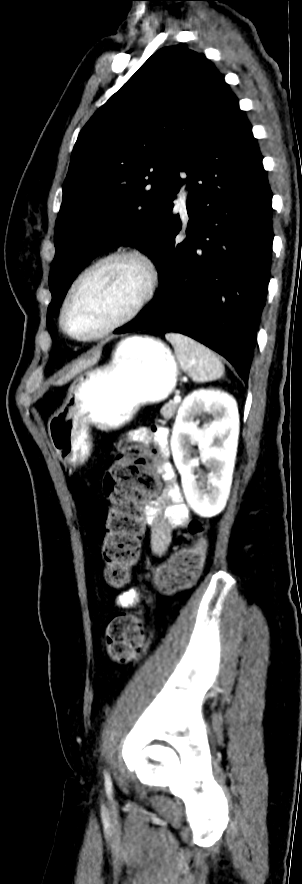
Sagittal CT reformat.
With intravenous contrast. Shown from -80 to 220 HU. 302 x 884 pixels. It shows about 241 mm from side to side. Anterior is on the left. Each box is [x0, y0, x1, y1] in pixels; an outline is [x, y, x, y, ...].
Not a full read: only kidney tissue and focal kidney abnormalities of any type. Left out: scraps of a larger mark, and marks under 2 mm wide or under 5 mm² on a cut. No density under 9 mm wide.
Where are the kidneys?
The left renal parenchyma is at [169, 386, 242, 520].
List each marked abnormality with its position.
No focal abnormality is marked in the left kidney on this image.